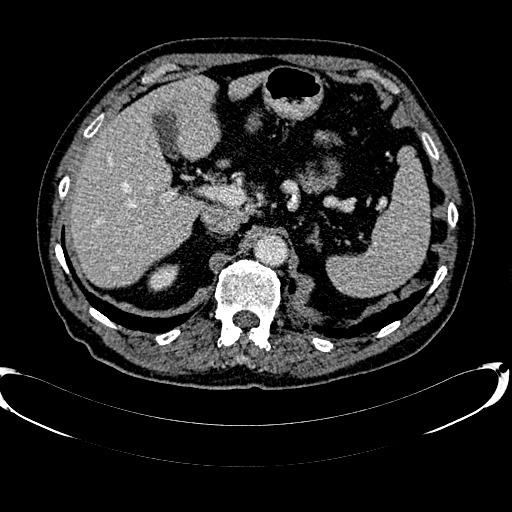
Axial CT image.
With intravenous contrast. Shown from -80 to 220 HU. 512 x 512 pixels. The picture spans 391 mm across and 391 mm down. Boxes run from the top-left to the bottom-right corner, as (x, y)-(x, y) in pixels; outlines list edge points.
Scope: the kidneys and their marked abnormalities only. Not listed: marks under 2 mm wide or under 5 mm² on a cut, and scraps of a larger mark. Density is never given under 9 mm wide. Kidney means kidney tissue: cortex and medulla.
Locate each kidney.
Right kidney (145, 263)-(183, 291), at the level of its upper pole. No left kidney on this image.
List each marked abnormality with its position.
No focal abnormality is marked in the right kidney on this image.